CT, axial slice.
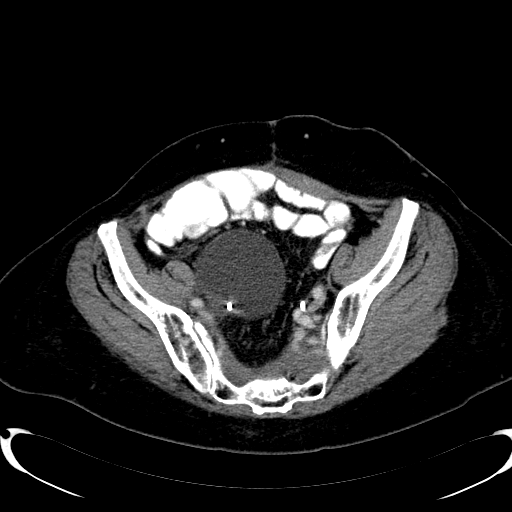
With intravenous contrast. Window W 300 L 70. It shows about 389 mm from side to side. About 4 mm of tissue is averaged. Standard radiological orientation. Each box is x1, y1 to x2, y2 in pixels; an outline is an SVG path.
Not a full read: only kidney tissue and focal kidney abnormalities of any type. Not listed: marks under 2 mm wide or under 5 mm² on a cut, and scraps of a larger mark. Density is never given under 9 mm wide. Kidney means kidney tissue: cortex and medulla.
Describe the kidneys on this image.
The slice lies below the level of the kidneys, by roughly 11 cm; no kidney tissue is cut.